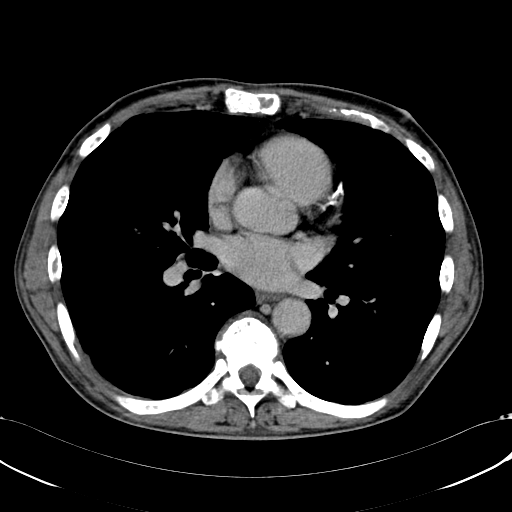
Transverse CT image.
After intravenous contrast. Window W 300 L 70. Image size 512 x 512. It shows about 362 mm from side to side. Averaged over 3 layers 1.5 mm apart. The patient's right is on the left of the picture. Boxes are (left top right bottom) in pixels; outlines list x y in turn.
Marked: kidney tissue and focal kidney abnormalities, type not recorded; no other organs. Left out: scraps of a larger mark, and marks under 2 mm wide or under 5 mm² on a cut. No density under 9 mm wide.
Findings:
The slice lies above the level of the kidneys, by roughly 12 cm; no kidney tissue is cut.